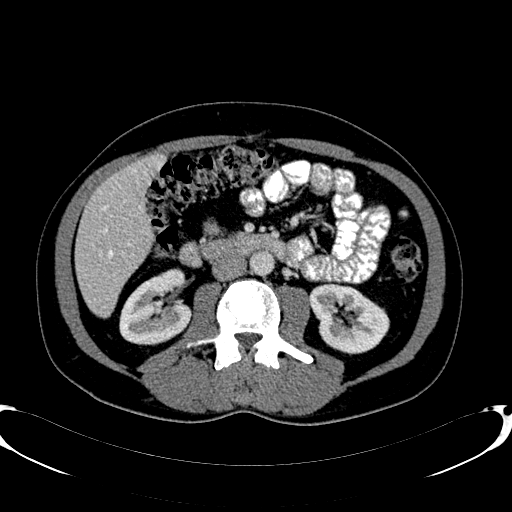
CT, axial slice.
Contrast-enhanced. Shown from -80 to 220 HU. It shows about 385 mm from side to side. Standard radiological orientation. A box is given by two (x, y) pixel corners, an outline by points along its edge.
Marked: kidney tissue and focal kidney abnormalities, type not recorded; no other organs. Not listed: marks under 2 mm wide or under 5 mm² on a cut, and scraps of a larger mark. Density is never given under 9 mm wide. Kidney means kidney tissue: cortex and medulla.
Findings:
The right renal parenchyma is at (117, 267)-(193, 346), cut through its interpolar region. Left kidney tissue: (307, 282)-(391, 354).
No focal abnormality is marked in either kidney on this image.